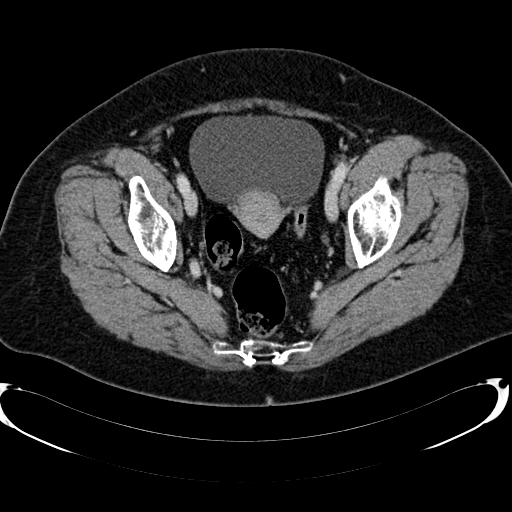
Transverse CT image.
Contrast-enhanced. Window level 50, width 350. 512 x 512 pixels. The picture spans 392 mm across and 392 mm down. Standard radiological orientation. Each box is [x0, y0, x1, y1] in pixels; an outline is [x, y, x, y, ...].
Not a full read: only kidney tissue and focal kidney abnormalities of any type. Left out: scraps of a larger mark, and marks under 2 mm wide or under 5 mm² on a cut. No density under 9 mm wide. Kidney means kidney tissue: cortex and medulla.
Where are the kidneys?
The slice lies below the level of the kidneys, by about 12 cm; no kidney tissue is cut.
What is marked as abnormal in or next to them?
None.